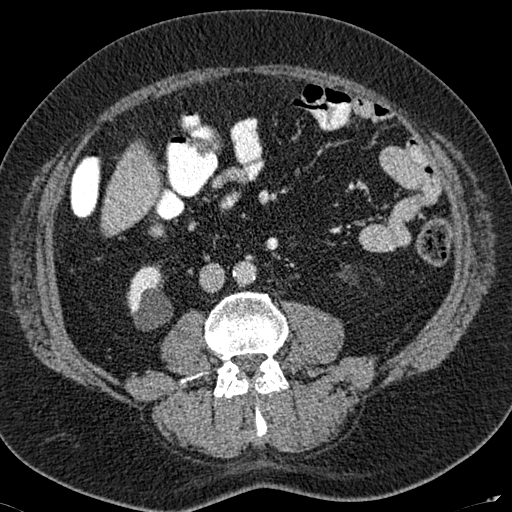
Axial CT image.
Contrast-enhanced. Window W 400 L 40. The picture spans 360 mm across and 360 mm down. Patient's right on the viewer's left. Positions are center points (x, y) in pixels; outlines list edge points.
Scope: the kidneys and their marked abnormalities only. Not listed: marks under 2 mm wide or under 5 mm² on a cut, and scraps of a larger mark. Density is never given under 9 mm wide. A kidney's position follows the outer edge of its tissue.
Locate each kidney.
Right kidney tissue: outline (148, 266) (158, 267) (159, 271) (161, 272) (161, 283) (159, 284) (159, 291) (155, 291) (150, 288) (145, 291) (141, 295) (139, 309) (135, 312) (133, 316) (128, 310) (128, 296) (132, 289) (132, 282) (134, 281) (134, 277) (137, 275) (139, 270), at the level of its lower pole. The left kidney is barely touched by this cut.
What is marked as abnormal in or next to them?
31 x 27 mm focal abnormality of the right kidney, posterior part, at center (153, 309); average density 5 HU, close to water in density.